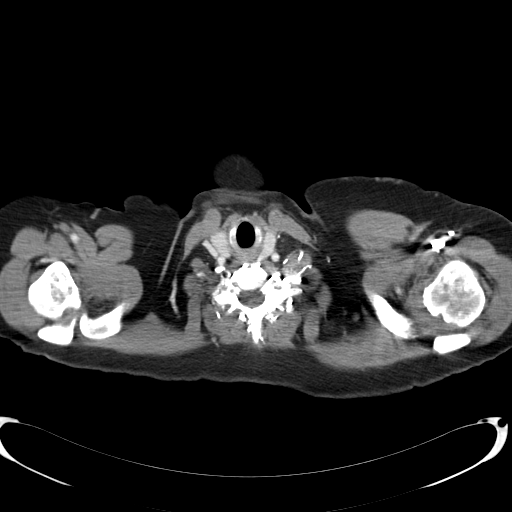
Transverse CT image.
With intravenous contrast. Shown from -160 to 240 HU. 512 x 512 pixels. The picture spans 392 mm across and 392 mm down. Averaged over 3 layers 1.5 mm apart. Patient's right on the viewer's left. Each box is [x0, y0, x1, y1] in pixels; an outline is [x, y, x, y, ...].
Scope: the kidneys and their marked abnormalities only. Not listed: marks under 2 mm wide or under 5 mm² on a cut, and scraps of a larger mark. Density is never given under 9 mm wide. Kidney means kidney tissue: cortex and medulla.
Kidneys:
No kidney is on this slice, which lies roughly 30 cm above the level of the kidneys.